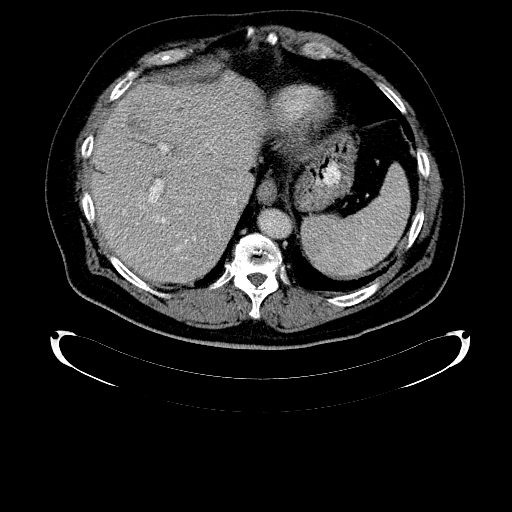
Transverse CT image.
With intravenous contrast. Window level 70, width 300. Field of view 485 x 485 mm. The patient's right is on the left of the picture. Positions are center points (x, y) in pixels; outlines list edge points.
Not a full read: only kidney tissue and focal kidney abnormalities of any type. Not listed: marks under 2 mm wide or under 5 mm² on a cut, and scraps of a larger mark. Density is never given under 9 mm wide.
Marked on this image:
The slice lies above the level of the kidneys, by about 5 cm; no kidney tissue is cut.